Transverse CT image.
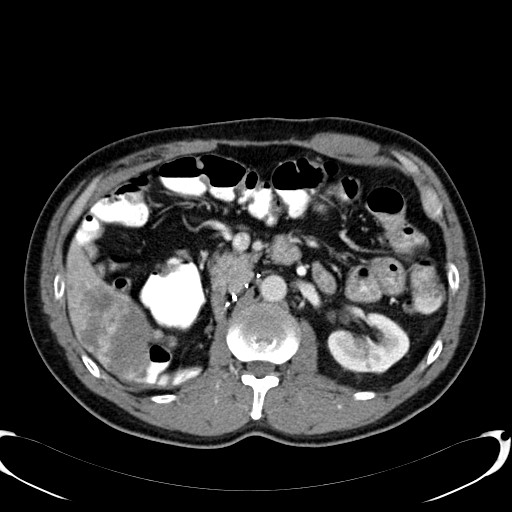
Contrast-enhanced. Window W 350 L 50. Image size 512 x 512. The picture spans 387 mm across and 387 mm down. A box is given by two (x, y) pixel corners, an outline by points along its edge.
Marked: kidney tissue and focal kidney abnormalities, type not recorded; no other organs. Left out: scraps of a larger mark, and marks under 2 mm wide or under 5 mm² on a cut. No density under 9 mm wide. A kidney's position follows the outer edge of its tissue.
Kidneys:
There is no right kidney. Left kidney tissue: outline (370, 314) (384, 315) (400, 325) (410, 341) (408, 352) (402, 359) (391, 366) (389, 369) (387, 369) (385, 372) (355, 372) (354, 370) (344, 368) (342, 365) (337, 363) (335, 358) (329, 351) (329, 336) (333, 332) (343, 331) (349, 333) (354, 339) (364, 341) (370, 340) (373, 343) (379, 343) (381, 340) (381, 336) (378, 330) (368, 323) (368, 316).
| Finding | Site and notes | Size | Density | Location |
|---|---|---|---|---|
| focal abnormality, left kidney | posterior part | 5 mm | - | (366, 361)-(371, 370) |